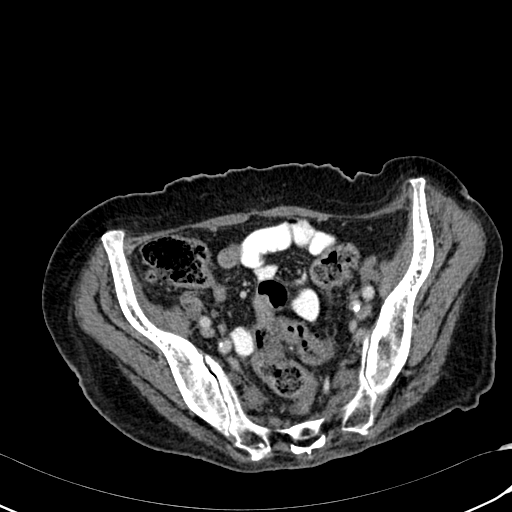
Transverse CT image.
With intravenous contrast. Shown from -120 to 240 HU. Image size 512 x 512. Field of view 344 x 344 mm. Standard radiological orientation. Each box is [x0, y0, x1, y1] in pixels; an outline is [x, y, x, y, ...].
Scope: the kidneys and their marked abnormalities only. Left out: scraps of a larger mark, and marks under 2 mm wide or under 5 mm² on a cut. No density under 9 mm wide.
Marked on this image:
No kidney is on this slice, which lies roughly 9 cm below the level of the kidneys.